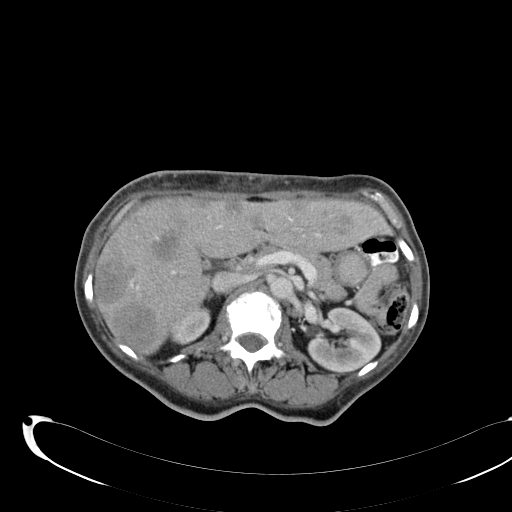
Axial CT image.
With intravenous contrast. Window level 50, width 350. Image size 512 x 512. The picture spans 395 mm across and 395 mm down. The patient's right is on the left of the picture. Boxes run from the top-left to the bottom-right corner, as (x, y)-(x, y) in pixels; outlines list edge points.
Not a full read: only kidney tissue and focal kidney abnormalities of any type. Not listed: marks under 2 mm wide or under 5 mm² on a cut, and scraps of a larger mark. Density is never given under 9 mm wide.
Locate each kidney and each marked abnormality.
The right renal parenchyma is at (171, 306)-(212, 346); the slice crosses its upper pole. Left kidney tissue: (308, 305)-(382, 373), cut through its mid portion.
The right kidney shows no marked lesion here.